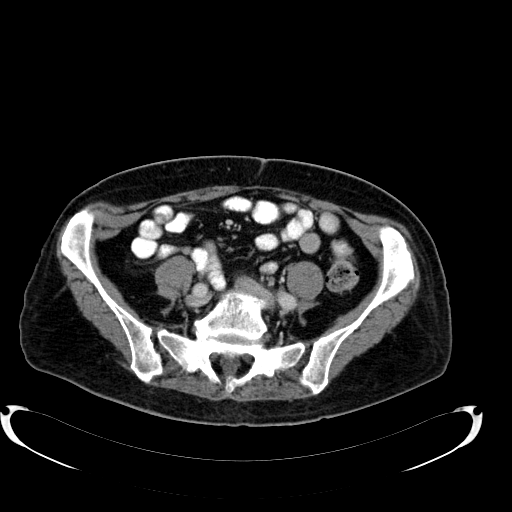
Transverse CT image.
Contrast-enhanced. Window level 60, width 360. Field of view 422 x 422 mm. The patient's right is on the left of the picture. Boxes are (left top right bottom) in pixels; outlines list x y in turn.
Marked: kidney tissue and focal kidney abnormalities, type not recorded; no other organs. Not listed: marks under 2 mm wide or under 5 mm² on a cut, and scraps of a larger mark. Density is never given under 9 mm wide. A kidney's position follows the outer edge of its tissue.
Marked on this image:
No kidney is on this slice, which lies about 7 cm below the level of the kidneys.